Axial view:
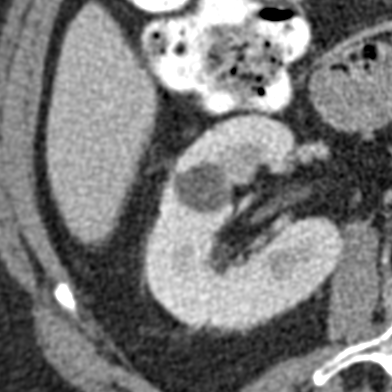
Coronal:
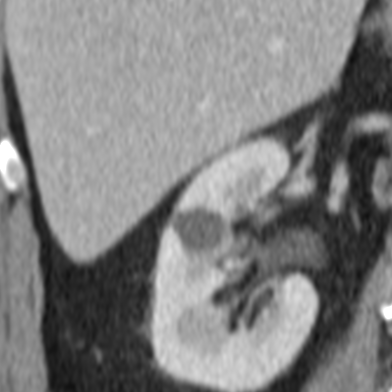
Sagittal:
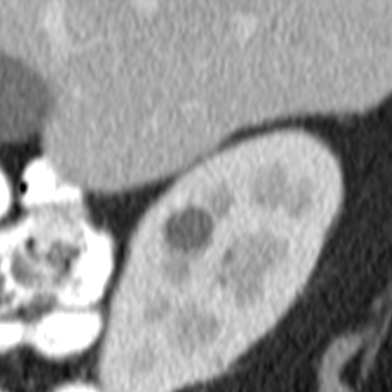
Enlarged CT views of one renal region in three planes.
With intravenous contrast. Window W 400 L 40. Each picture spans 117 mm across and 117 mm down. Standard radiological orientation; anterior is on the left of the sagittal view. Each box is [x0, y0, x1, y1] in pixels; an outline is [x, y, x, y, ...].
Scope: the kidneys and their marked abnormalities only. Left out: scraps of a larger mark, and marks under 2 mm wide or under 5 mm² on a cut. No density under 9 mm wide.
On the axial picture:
Right kidney tissue: in two parts, outline [169, 184, 172, 184, 174, 199, 182, 208, 191, 209, 197, 213, 208, 213, 229, 208, 226, 221, 221, 224, 219, 240, 216, 245, 216, 259, 220, 269, 227, 269, 229, 265, 243, 262, 252, 251, 261, 246, 265, 241, 271, 239, 283, 225, 304, 222, 306, 218, 326, 218, 328, 222, 336, 225, 338, 232, 338, 255, 334, 268, 329, 271, 326, 279, 320, 282, 319, 288, 314, 293, 308, 295, 303, 302, 293, 305, 282, 316, 261, 321, 257, 326, 251, 328, 194, 328, 188, 325, 186, 321, 172, 316, 158, 302, 153, 290, 149, 288, 146, 278, 148, 241, 153, 237, 153, 230, 158, 220, 158, 211, 162, 209, 162, 197, 165, 192, 165, 186] and outline [236, 117, 267, 117, 269, 121, 279, 122, 291, 136, 289, 158, 265, 164, 263, 168, 253, 171, 243, 183, 231, 189, 228, 186, 228, 179, 223, 167, 212, 161, 190, 164, 183, 171, 173, 171, 174, 163, 206, 131, 215, 129, 220, 124, 232, 122]; the slice crosses its mid portion.
- The right kidney has an abnormality of 1.9 x 1.6 cm, anterolateral part, at [170, 159, 235, 215]; attenuation near 15 HU, near water density, hypodense to the adjacent parenchyma (145 HU).
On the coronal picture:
Right kidney tissue: outline [260, 139, 276, 139, 284, 145, 288, 154, 287, 170, 272, 192, 253, 211, 243, 214, 237, 221, 232, 230, 236, 237, 234, 254, 222, 268, 221, 282, 212, 296, 212, 301, 226, 311, 228, 321, 232, 326, 248, 324, 267, 303, 275, 285, 283, 275, 300, 273, 306, 276, 313, 287, 316, 298, 316, 311, 310, 333, 282, 373, 276, 375, 267, 384, 251, 391, 220, 391, 204, 385, 183, 383, 167, 373, 158, 362, 153, 339, 149, 331, 153, 321, 156, 265, 163, 235, 168, 226, 172, 227, 181, 245, 188, 253, 208, 252, 216, 247, 231, 230, 221, 214, 207, 208, 203, 204, 195, 204, 183, 212, 176, 212, 176, 205, 187, 186, 194, 180, 196, 174, 206, 165, 221, 154, 242, 144].
- 1.7 x 1.5 cm abnormality of the right kidney, mid portion, at [170, 201, 231, 255].
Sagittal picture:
The right renal parenchyma is at [96, 128, 346, 391].
- The right kidney has an abnormality of 1.6 x 1.5 cm, anterior mid portion, at [160, 201, 215, 255].
The abnormality at [170, 159, 235, 215] (axial), [170, 201, 231, 255] (coronal) and [160, 201, 215, 255] (sagittal) is one and the same: right kidney, anterolateral mid portion, 18 x 16 x 15 mm (transverse x AP x craniocaudal).